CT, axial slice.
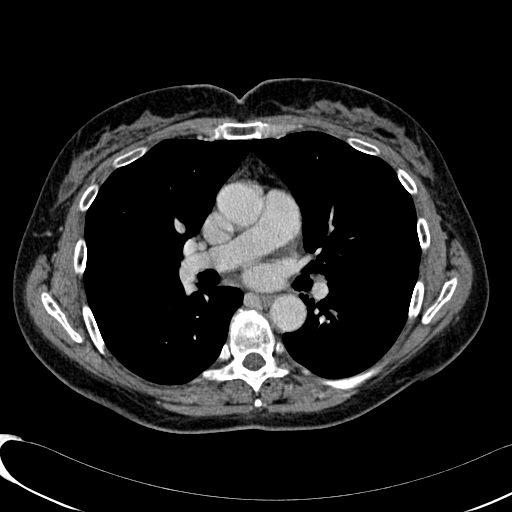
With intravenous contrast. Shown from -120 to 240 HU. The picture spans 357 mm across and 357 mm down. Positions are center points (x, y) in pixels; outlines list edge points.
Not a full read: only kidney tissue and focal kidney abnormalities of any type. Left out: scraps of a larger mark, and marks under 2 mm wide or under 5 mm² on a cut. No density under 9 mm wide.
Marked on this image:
No kidney is on this slice, which lies about 14 cm above the level of the kidneys.